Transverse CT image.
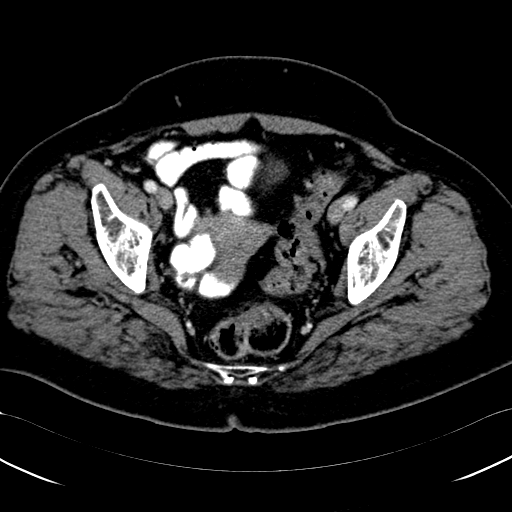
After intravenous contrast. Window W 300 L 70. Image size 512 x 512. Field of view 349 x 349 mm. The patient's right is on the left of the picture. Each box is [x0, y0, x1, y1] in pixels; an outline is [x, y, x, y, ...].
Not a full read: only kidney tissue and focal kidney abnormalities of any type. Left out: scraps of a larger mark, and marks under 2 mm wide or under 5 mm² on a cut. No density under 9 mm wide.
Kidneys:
This slice is about 12 cm below the level of the kidneys and shows no kidney.